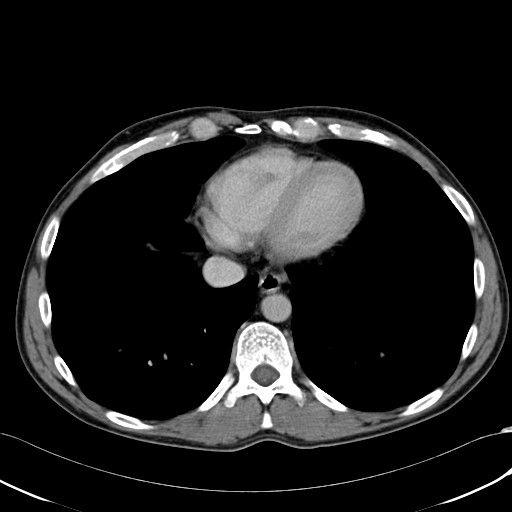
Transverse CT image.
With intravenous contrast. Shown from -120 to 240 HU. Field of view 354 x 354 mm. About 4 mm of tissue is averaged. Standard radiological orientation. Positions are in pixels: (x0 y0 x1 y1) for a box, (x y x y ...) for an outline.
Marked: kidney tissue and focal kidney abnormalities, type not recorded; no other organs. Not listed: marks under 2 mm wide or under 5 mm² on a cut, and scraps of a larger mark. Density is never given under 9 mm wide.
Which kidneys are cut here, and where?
This slice is about 7 cm above the level of the kidneys and shows no kidney.
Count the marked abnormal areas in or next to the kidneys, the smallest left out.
None.